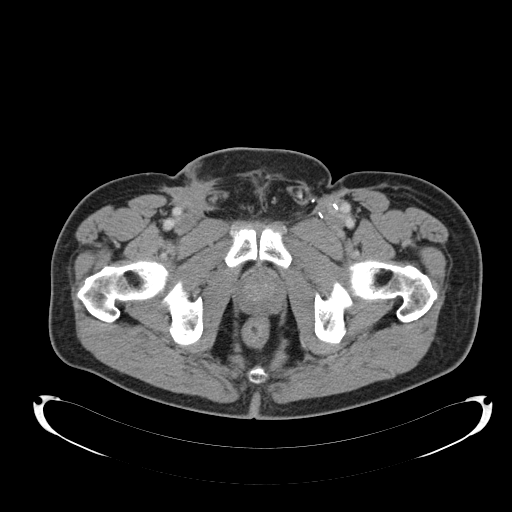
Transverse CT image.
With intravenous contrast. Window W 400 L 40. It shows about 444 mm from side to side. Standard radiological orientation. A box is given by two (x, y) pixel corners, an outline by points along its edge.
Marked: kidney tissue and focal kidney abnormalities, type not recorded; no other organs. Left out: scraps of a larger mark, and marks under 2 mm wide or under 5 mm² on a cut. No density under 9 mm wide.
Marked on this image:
The slice lies below the level of the kidneys, by about 20 cm; no kidney tissue is cut.